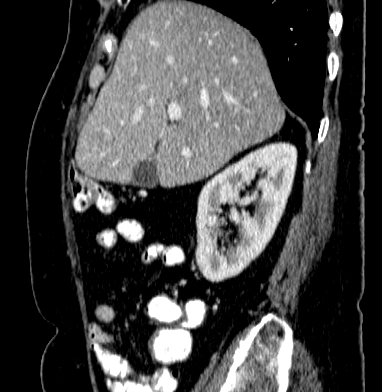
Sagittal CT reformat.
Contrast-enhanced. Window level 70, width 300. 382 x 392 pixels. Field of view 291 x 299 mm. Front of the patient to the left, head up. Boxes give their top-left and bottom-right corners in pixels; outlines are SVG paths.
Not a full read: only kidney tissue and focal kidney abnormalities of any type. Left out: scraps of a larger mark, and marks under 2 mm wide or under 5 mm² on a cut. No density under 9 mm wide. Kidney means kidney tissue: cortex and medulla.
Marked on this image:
Right kidney tissue: outline M268 144H292L297 149V166L294 171L292 189L289 192V197L286 201L284 210L281 214V219L276 226V231L273 234L271 240L265 246L263 252L256 260H254L238 276H235L229 280H224L218 284H213L205 279L197 264L196 250L198 243V197L202 189L210 179L215 177L218 173H220L227 167H230L234 163H237L241 159L249 155L251 152L259 148H262Z.
No focal abnormality is marked in the right kidney on this image.